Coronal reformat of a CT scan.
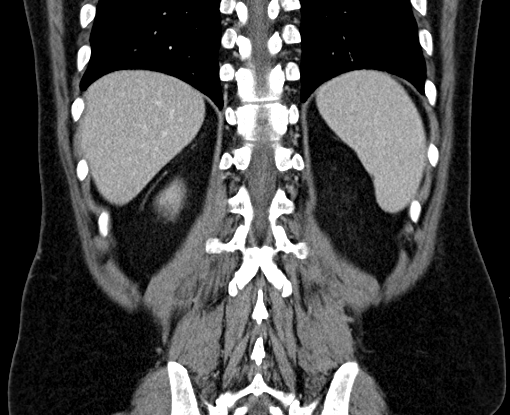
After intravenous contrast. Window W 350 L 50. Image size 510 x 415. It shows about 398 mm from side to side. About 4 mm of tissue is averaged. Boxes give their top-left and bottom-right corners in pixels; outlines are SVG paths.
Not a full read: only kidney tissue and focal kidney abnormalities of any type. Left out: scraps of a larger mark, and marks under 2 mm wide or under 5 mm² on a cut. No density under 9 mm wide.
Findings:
Right kidney tissue: x1=157 y1=181 x2=183 y2=217. No left kidney on this image.
No lesion is recorded in the right kidney on this cut.